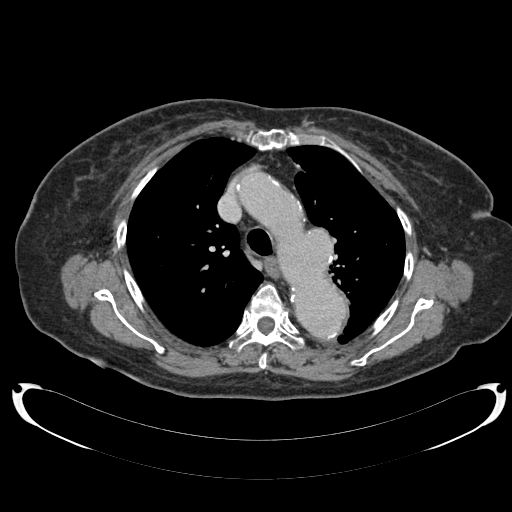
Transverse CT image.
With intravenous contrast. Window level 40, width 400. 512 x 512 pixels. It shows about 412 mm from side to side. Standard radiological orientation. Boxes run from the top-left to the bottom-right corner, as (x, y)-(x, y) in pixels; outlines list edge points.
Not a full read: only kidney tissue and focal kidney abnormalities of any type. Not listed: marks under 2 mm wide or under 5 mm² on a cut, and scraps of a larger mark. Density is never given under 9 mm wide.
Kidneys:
This slice is about 18 cm above the level of the kidneys and shows no kidney.